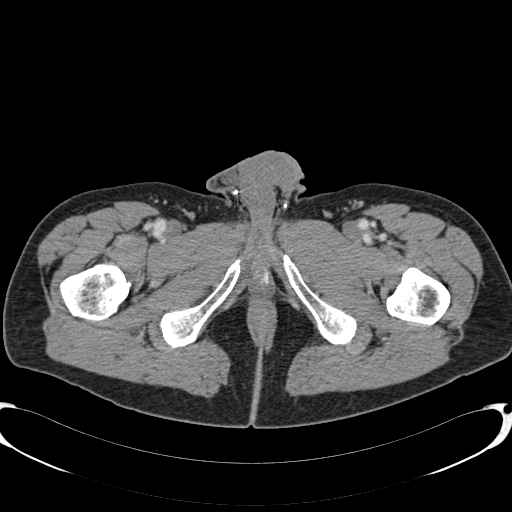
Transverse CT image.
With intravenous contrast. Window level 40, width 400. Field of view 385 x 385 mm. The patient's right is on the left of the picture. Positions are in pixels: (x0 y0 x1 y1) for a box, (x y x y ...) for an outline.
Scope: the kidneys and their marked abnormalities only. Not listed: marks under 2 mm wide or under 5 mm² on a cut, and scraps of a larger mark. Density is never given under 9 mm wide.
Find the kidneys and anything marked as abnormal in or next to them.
The slice lies below the level of the kidneys, by about 21 cm; no kidney tissue is cut.